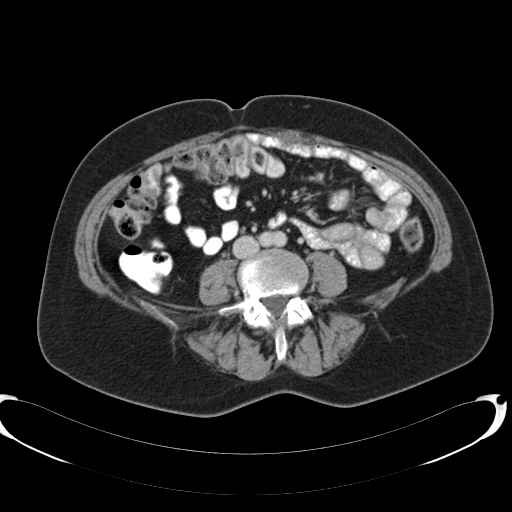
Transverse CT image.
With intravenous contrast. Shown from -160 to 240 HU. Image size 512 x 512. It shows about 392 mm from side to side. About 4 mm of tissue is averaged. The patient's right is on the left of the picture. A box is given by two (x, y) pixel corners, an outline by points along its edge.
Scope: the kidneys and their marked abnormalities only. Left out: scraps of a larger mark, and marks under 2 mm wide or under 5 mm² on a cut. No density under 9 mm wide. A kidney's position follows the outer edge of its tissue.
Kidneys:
No kidney is on this slice, which lies less than 3 cm below the level of the kidneys.